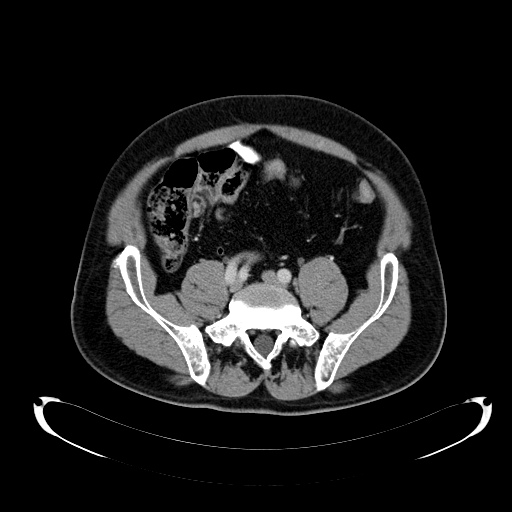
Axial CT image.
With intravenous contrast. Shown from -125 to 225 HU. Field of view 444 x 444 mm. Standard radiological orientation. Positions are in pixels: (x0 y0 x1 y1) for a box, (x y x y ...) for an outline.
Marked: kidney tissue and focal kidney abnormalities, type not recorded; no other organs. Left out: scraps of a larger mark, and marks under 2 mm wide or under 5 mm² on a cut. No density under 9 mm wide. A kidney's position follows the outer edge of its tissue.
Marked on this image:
The slice lies below the level of the kidneys, by about 6 cm; no kidney tissue is cut.